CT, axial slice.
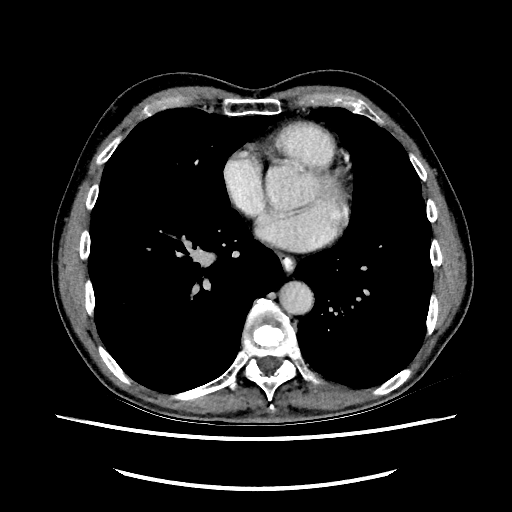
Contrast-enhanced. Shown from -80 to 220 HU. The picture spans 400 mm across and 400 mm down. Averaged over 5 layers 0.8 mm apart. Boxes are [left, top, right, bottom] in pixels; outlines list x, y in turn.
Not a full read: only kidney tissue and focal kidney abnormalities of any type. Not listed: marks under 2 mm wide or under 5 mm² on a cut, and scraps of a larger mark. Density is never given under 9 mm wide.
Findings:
This slice is roughly 8 cm above the level of the kidneys and shows no kidney.